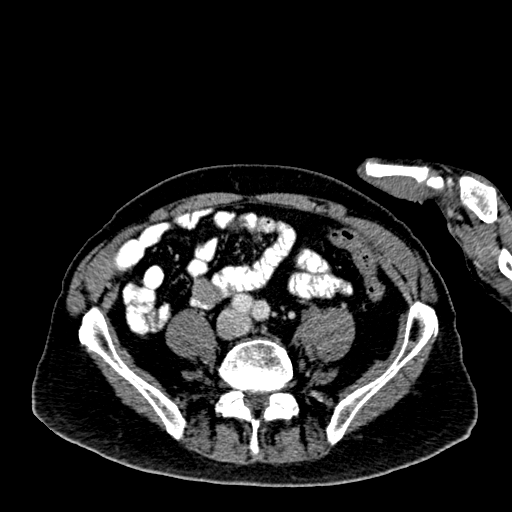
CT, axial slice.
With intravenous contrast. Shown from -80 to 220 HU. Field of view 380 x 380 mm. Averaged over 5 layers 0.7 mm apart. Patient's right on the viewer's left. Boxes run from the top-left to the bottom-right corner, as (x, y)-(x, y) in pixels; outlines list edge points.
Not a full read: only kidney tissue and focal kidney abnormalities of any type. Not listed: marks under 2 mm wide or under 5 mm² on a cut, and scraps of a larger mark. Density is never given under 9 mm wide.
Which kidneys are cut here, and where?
This slice is roughly 3 cm below the level of the kidney and shows no kidney.
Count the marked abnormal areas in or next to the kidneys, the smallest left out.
None.